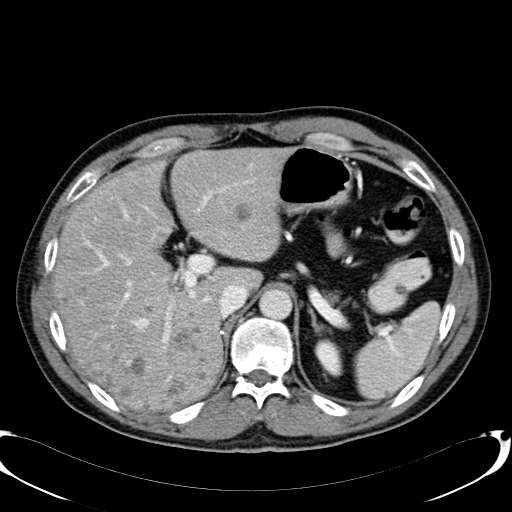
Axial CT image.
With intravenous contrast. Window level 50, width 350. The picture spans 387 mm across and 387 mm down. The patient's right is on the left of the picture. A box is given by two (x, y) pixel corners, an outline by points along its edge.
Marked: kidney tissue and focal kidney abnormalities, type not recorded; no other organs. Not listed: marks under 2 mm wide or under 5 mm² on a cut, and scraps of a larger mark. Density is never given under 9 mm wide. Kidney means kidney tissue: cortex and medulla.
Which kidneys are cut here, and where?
No right kidney on this image. Left kidney tissue: outline (321, 340) (331, 341) (339, 349) (341, 359) (341, 373) (339, 376) (332, 376) (330, 373) (328, 373) (324, 369) (324, 367) (321, 365) (318, 357) (316, 356) (315, 347) (316, 344), at the level of its upper pole.
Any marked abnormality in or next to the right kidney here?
No.
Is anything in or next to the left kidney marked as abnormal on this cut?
No. No lesion is recorded in the left kidney on this cut.